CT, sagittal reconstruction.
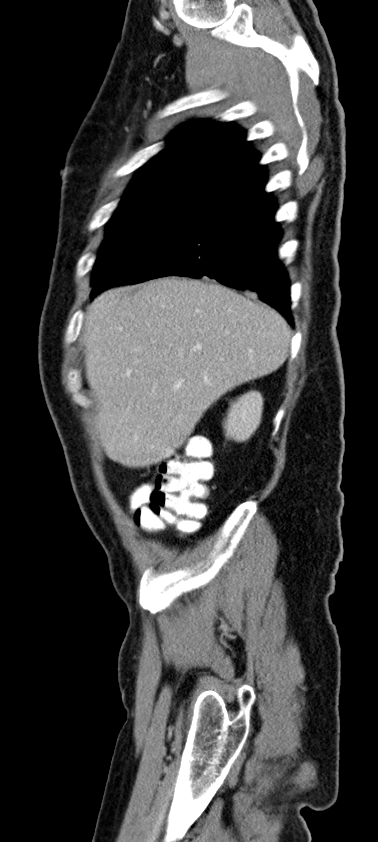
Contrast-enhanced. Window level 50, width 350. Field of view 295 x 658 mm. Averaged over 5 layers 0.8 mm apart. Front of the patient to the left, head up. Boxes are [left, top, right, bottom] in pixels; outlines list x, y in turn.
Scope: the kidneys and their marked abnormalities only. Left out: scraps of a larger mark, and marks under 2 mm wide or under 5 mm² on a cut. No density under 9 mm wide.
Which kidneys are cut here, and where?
Right kidney [223, 390, 265, 442].
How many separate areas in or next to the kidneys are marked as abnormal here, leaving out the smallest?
None.
No focal abnormality is marked in the right kidney on this image.